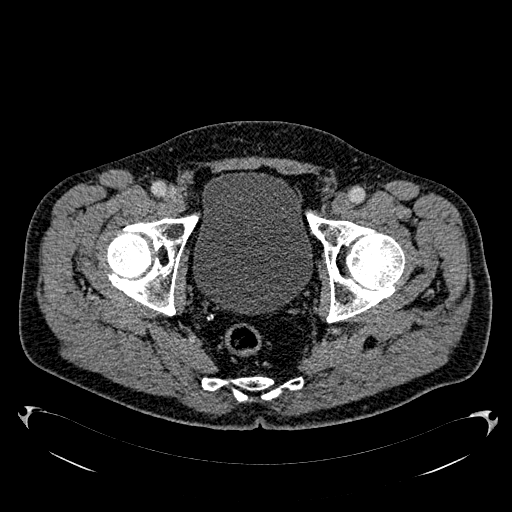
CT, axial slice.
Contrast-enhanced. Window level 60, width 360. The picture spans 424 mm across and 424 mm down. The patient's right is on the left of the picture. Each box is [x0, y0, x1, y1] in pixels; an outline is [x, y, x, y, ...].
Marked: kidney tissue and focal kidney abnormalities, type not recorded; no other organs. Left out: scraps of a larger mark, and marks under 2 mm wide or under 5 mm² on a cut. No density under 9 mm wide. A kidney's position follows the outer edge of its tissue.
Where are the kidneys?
This slice is about 16 cm below the level of the kidney and shows no kidney.
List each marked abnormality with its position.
None.